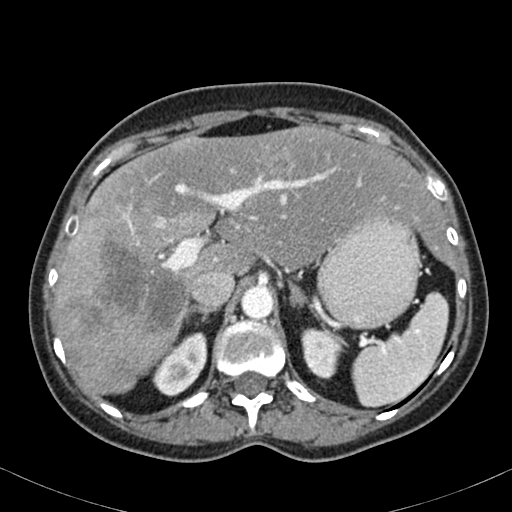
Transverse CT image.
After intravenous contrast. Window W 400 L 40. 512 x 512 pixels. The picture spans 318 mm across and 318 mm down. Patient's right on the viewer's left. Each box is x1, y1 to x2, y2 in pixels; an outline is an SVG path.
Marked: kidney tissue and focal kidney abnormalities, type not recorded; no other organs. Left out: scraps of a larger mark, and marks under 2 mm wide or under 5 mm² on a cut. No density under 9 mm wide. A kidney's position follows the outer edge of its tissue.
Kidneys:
Right kidney tissue: outline M193 334L202 335L205 340L207 359L204 366L197 378L186 390L176 395H167L156 386L154 375L159 366L189 336Z, at the level of its upper third. Left kidney tissue: outline M309 330L319 331L329 336L338 346V358L336 368L334 373L329 377L319 376L310 369L307 363L303 338L306 331Z, at the level of its upper third.
No lesion is recorded in either kidney on this cut.